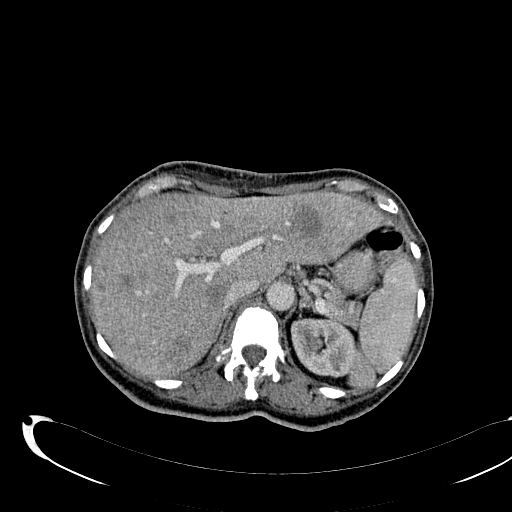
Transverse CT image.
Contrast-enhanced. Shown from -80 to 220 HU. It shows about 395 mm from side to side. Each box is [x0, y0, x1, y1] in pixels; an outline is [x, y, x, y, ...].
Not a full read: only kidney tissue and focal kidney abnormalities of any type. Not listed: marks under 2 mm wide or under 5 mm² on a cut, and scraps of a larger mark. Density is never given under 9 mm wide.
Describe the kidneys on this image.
The right kidney is not seen on this cut. Left kidney tissue: [290, 318, 356, 379], at the level of its upper pole.
No focal abnormality is marked in the left kidney on this image.